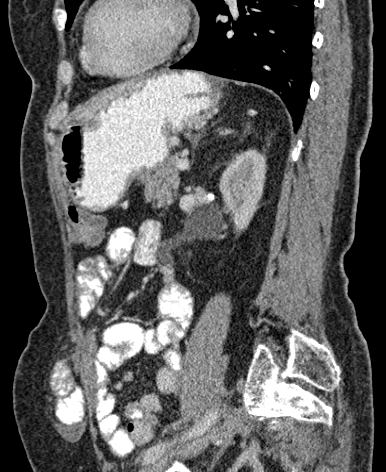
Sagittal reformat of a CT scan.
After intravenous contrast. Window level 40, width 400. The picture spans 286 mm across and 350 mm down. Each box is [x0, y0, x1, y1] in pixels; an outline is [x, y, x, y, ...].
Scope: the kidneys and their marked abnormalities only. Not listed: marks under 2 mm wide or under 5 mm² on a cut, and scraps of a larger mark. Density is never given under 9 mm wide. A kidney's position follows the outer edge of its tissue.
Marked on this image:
Left kidney tissue: [218, 150, 267, 232].
The left kidney shows no marked abnormality here.